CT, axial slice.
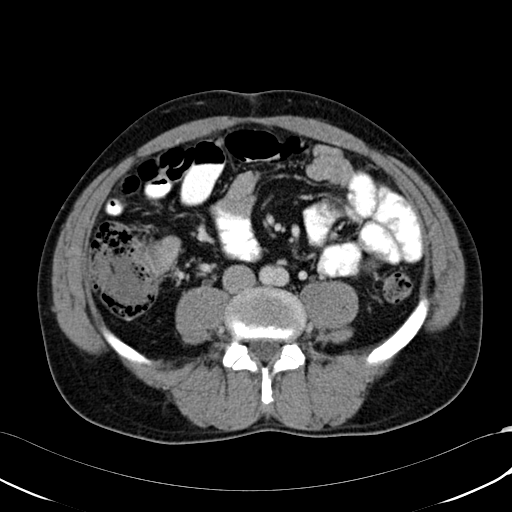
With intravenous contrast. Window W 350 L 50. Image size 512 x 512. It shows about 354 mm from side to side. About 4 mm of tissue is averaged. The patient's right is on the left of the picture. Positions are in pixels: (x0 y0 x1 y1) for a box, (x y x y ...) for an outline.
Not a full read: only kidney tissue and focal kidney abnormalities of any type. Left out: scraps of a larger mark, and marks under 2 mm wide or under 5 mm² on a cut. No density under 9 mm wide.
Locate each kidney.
The slice lies below the level of the kidneys, by less than 3 cm; no kidney tissue is cut.
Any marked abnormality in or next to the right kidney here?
No.
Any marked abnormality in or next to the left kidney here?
No.